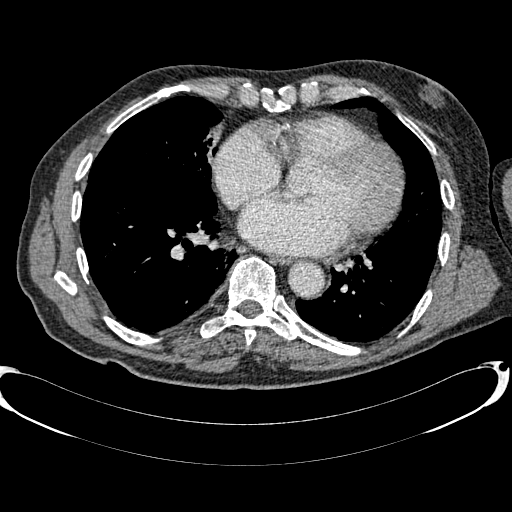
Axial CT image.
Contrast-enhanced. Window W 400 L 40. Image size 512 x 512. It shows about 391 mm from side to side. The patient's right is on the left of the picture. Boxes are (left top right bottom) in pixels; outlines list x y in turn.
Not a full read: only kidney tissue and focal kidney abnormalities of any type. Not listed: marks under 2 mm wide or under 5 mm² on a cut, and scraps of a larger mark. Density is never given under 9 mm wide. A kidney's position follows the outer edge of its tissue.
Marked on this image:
This slice is about 11 cm above the level of the kidneys and shows no kidney.